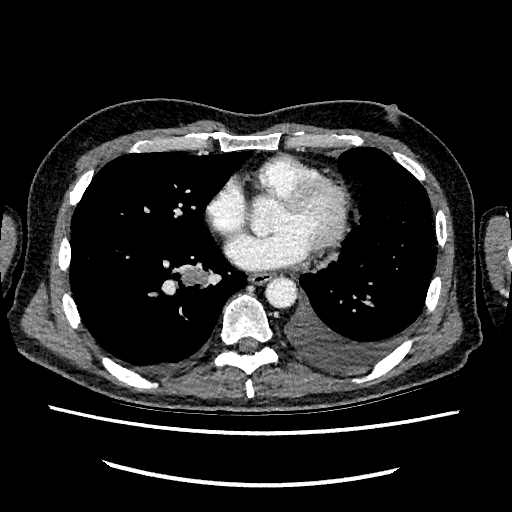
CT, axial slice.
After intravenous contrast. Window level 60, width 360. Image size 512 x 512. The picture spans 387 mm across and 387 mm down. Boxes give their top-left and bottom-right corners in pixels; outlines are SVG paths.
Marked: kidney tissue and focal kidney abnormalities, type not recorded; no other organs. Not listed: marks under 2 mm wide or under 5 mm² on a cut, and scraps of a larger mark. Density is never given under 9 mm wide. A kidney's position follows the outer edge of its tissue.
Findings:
No kidney is on this slice, which lies about 11 cm above the level of the kidney.